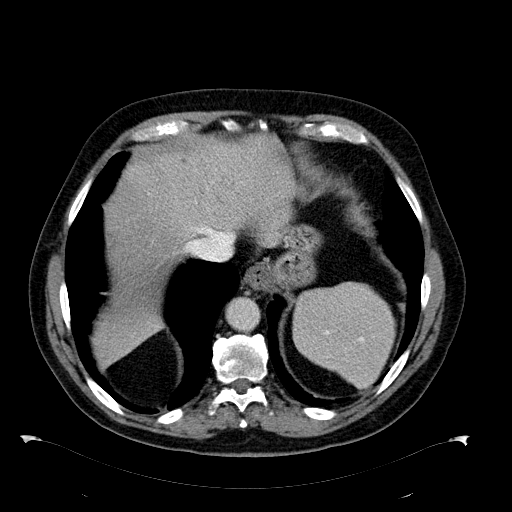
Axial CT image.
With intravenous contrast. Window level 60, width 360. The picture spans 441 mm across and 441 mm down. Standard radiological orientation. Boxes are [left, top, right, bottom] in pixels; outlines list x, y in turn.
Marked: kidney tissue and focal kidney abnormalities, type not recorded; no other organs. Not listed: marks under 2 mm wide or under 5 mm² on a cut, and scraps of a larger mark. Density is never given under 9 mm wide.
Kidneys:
This slice is roughly 3 cm above the level of the kidneys and shows no kidney.